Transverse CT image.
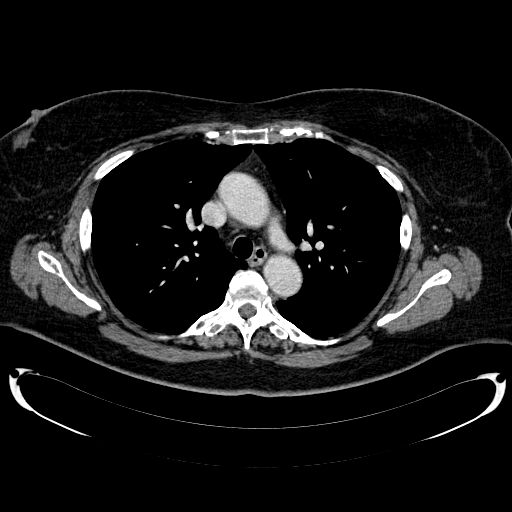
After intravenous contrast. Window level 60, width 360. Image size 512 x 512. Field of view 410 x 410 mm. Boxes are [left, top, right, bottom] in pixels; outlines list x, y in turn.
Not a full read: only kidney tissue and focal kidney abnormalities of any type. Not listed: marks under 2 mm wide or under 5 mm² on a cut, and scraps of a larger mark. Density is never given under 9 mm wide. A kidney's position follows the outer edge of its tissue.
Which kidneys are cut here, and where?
The slice lies above the level of the kidney, by roughly 23 cm; no kidney tissue is cut.
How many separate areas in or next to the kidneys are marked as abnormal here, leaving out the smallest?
None.